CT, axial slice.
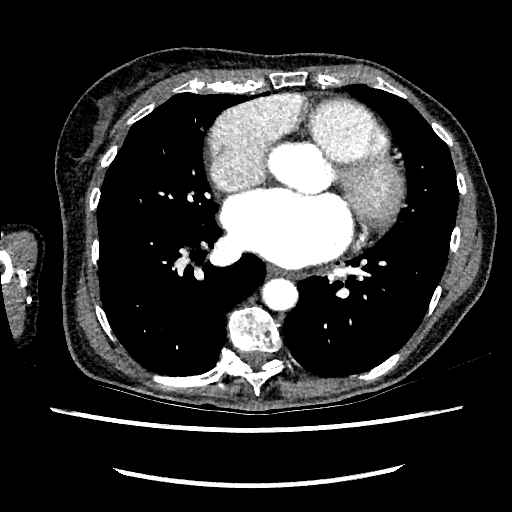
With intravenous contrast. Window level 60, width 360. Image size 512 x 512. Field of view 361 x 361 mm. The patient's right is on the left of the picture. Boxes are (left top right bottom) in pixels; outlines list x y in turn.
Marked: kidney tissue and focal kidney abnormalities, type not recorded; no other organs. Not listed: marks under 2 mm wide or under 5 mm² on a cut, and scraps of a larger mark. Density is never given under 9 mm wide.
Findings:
No kidney is on this slice, which lies about 7 cm above the level of the kidneys.